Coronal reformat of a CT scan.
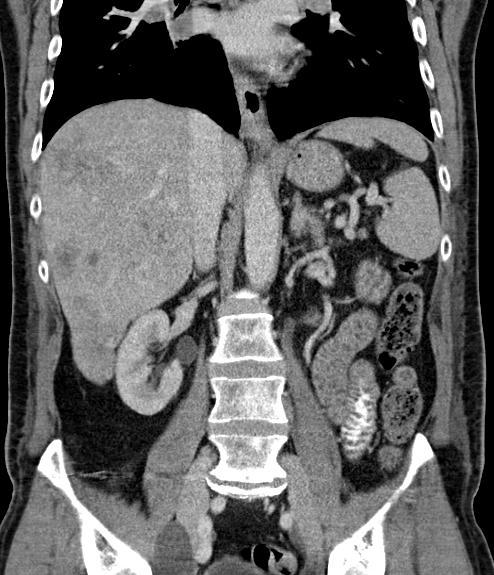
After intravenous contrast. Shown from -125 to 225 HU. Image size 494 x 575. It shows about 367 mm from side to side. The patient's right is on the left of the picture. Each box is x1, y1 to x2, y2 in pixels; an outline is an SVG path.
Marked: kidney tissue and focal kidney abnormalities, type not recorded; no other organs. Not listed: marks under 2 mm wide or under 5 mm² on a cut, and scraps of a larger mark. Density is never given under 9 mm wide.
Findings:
Right kidney x1=114 y1=309 x2=184 y2=417. No left kidney on this image.
No focal abnormality is marked in the right kidney on this image.